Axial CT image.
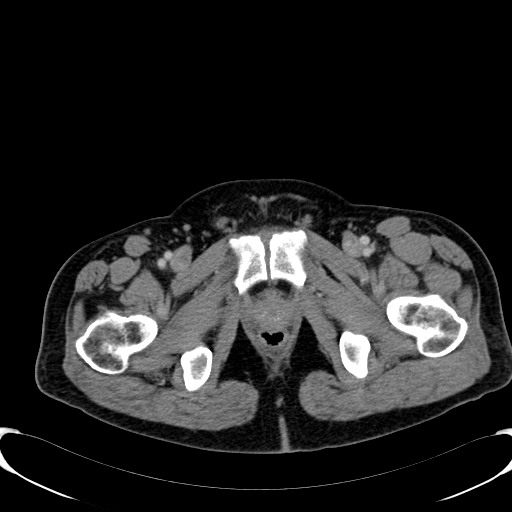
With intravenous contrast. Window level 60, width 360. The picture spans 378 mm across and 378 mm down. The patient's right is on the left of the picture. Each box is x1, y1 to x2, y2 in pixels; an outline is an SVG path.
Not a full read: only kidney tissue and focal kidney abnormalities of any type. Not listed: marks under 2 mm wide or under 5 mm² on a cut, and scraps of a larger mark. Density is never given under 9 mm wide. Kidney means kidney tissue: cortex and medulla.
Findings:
No kidney is on this slice, which lies roughly 18 cm below the level of the kidney.